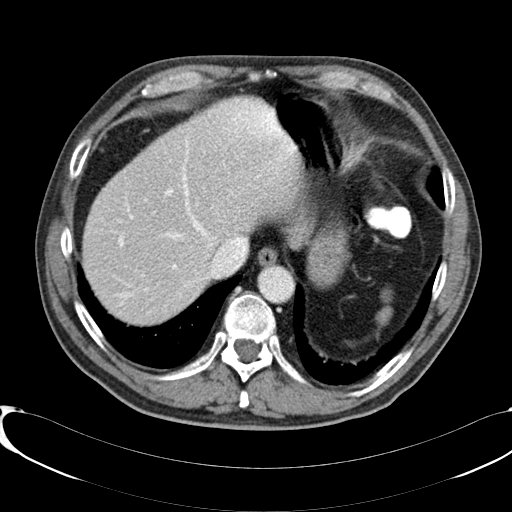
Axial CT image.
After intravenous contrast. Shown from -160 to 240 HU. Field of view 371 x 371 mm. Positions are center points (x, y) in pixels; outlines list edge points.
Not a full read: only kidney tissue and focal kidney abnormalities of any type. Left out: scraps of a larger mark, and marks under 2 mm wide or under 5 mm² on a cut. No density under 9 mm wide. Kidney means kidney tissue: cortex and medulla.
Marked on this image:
No kidney is on this slice, which lies roughly 6 cm above the level of the kidneys.